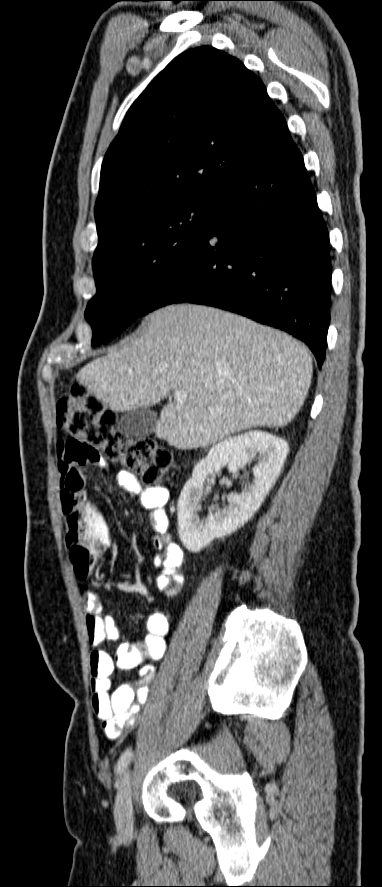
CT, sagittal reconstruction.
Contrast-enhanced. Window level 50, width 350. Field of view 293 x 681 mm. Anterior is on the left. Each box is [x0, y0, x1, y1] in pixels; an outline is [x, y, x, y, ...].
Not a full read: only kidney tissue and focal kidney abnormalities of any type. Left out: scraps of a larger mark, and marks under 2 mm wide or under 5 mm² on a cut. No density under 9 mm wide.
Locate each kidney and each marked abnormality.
Right kidney tissue: outline [246, 432, 266, 432, 274, 436, 279, 436, 287, 442, 287, 457, 283, 463, 282, 471, 277, 478, 277, 482, 274, 484, 272, 490, 266, 496, 259, 510, 256, 512, 249, 522, 247, 522, 241, 528, 227, 537, 219, 537, 212, 541, 207, 547, 200, 551, 199, 553, 191, 553, 180, 541, 177, 529, 177, 504, 179, 495, 184, 485, 191, 477, 196, 464, 201, 459, 204, 458, 210, 448, 216, 444, 219, 444, 223, 440, 228, 440, 233, 436, 238, 436].
The right kidney shows no marked focal abnormality here.